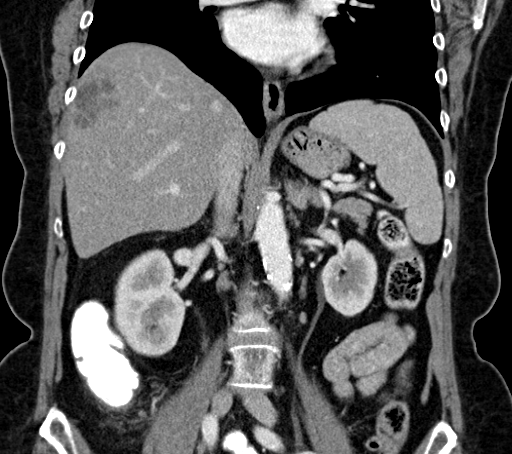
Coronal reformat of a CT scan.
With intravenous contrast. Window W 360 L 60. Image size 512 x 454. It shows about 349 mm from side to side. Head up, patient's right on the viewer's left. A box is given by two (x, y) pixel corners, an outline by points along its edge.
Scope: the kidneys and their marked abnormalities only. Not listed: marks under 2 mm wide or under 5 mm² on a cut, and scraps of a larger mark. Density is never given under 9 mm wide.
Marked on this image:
Right kidney (113, 248)-(187, 359). The left renal parenchyma is at (319, 238)-(379, 319).
No focal abnormality is marked in either kidney on this image.